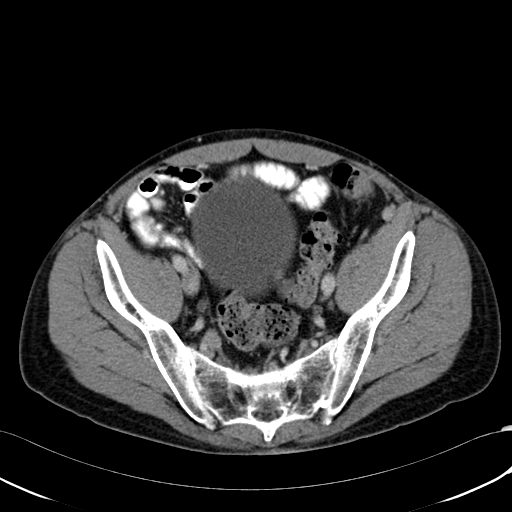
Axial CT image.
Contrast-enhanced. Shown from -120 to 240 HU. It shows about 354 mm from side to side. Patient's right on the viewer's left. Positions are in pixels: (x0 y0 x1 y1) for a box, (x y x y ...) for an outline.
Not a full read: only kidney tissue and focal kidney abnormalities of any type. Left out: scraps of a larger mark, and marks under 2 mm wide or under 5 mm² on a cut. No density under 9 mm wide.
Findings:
No kidney is on this slice, which lies about 10 cm below the level of the kidneys.